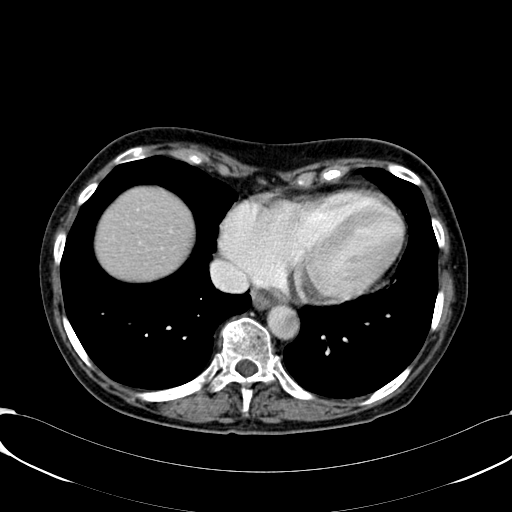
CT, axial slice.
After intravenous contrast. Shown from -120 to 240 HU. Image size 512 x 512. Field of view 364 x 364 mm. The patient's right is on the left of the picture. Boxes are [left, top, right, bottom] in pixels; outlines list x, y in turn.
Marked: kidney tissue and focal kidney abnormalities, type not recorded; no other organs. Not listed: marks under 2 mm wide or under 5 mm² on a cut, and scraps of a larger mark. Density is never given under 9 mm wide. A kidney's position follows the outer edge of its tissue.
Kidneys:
The slice lies above the level of the kidneys, by roughly 9 cm; no kidney tissue is cut.